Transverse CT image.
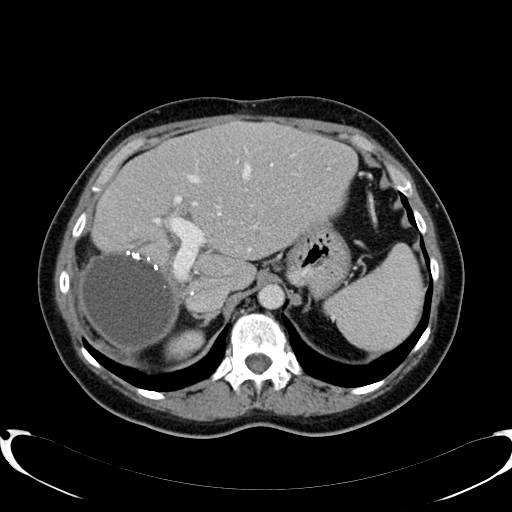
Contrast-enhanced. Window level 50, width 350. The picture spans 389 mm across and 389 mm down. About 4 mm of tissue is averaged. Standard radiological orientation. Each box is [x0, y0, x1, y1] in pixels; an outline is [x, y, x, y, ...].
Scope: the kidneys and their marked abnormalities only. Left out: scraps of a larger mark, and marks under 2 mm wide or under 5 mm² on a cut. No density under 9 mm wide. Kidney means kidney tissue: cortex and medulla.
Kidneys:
Right kidney [164, 328, 205, 361], at the level of its upper pole. The left kidney is not seen on this cut.
The right kidney shows no marked focal abnormality here.